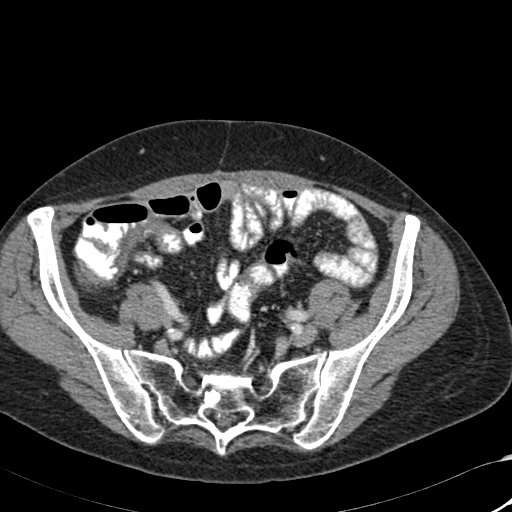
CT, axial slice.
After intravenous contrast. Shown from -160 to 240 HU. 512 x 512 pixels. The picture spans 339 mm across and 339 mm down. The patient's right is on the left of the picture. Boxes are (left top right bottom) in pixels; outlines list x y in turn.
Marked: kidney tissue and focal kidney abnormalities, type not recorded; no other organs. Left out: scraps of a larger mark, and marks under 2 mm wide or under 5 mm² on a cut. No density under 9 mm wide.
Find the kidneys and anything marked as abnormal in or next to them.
The slice lies below the level of the kidney, by roughly 9 cm; no kidney tissue is cut.